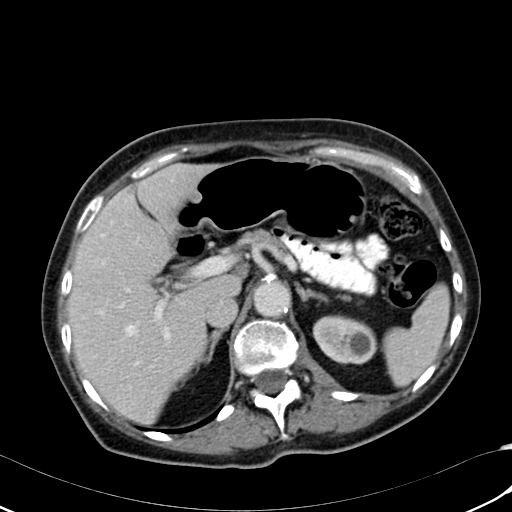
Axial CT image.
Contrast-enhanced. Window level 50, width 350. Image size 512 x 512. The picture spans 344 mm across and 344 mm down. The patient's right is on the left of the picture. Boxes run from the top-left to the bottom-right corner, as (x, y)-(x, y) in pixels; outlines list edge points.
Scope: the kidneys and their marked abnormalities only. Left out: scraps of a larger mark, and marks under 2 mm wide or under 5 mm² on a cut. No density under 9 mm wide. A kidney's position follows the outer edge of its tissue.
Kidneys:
The right kidney is not seen on this cut. Left kidney tissue: (312, 315)-(378, 366), at the level of its upper third.
[{"finding": "lesion", "kidney": "left", "site": "lateral part", "size": "15 x 14 mm", "density": "attenuation near 5 HU, near water density", "location": "(348, 332)-(371, 356)"}]